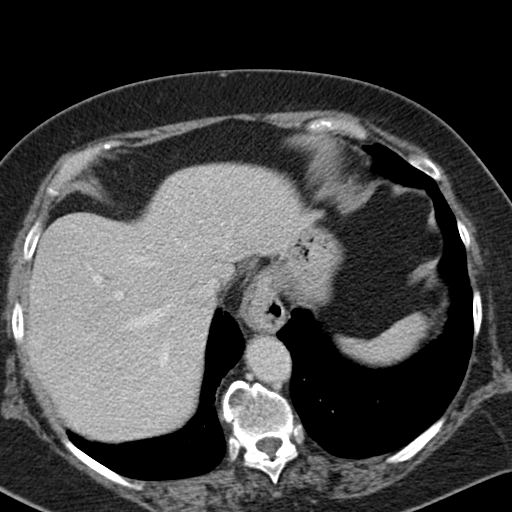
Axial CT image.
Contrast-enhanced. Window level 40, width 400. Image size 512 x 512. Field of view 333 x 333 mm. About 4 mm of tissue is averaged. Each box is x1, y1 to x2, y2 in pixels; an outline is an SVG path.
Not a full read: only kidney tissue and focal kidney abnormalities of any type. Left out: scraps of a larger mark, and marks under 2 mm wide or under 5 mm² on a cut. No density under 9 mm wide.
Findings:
No kidney is on this slice, which lies roughly 4 cm above the level of the kidneys.